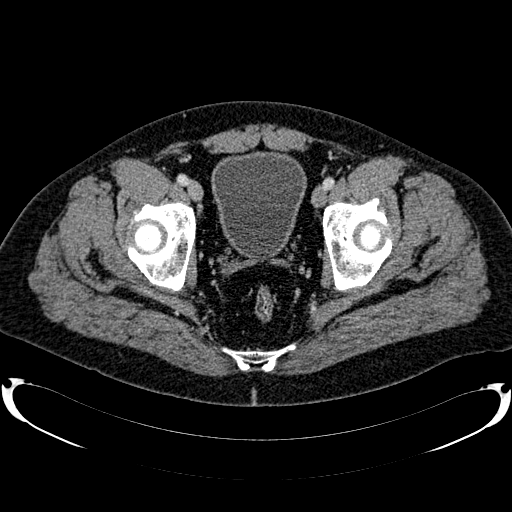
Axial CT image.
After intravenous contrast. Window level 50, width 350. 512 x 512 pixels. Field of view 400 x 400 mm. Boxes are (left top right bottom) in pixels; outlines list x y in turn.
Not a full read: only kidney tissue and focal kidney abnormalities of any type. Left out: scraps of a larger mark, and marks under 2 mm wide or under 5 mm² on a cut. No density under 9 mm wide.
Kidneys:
No kidney is on this slice, which lies about 17 cm below the level of the kidneys.